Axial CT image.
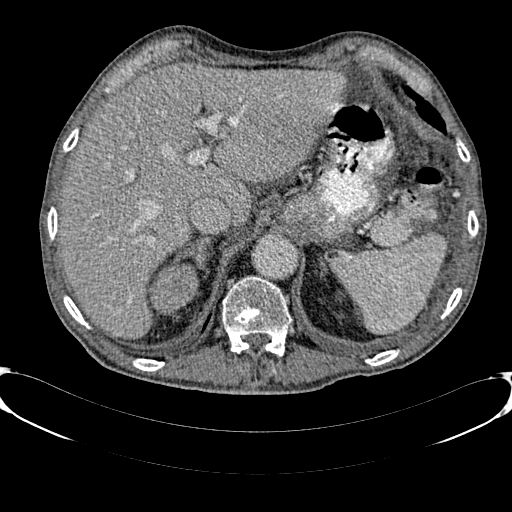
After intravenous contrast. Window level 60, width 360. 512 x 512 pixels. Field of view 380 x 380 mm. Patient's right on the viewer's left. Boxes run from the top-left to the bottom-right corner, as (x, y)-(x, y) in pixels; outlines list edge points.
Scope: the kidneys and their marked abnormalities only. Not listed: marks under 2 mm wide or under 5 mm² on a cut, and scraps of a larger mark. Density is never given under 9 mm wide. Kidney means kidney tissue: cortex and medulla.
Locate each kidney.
Right kidney tissue: outline (174, 262) (179, 262) (184, 266) (187, 266) (192, 269) (196, 275) (196, 292) (189, 302) (171, 310) (160, 310) (154, 306) (151, 300) (151, 291) (153, 289) (154, 282) (157, 279) (159, 273) (163, 268). No left kidney tissue is outlined on this cut, only the abnormality.
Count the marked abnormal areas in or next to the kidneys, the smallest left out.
One.
Left renal abnormality, at (332, 288)-(347, 304); only its edge is cut here.
The right kidney shows no marked abnormality here.